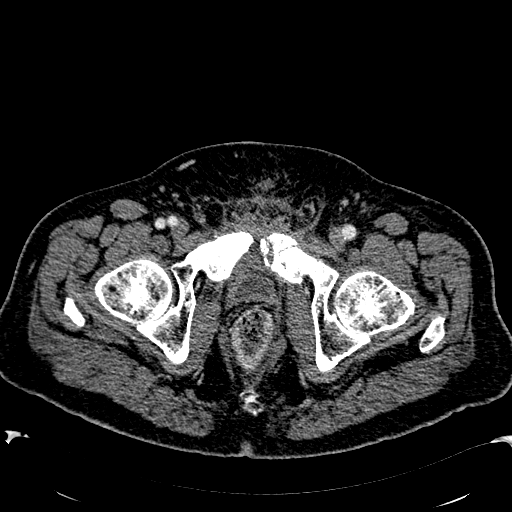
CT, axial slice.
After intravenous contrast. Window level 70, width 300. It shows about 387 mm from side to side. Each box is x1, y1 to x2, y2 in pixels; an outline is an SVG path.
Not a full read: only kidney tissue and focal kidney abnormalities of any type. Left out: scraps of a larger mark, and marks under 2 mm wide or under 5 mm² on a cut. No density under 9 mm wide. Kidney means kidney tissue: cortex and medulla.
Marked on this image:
The slice lies below the level of the kidneys, by about 19 cm; no kidney tissue is cut.